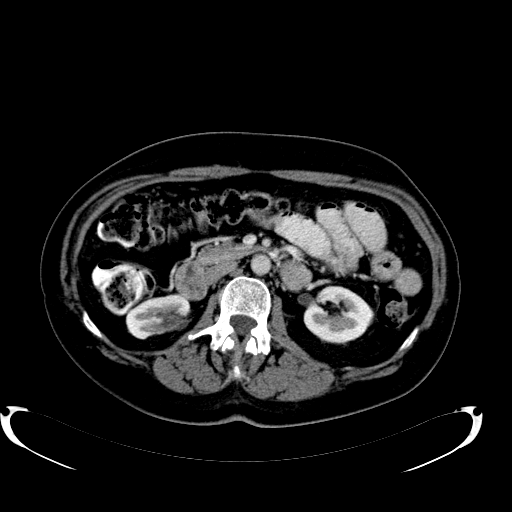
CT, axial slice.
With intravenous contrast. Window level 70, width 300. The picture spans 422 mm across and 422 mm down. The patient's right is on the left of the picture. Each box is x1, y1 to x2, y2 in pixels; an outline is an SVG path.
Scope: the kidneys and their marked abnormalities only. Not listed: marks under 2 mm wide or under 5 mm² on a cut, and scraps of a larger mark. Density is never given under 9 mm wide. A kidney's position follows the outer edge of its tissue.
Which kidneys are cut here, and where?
The right renal parenchyma is at x1=124 y1=293 x2=191 y2=341, at the level of its lower pole. Left kidney x1=302 y1=284 x2=376 y2=345.
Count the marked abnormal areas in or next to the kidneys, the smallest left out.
None.
No focal abnormality is marked in either kidney on this image.